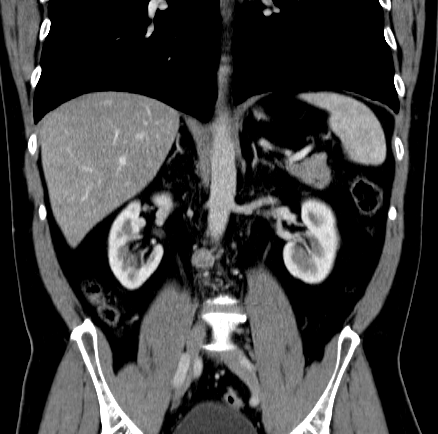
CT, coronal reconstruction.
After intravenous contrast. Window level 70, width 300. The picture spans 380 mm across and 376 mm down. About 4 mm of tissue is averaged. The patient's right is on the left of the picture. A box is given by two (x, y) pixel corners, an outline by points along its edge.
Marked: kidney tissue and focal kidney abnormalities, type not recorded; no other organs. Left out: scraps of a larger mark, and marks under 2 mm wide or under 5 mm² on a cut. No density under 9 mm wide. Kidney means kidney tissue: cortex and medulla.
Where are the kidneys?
Right kidney tissue: in two parts, outline (135, 200) (138, 200) (141, 203) (138, 224) (140, 233) (129, 243) (130, 249) (138, 258) (138, 261) (141, 265) (149, 256) (154, 247) (161, 246) (163, 248) (163, 254) (159, 266) (152, 275) (140, 287) (134, 290) (129, 290) (117, 280) (112, 272) (109, 262) (108, 237) (114, 220) (127, 205) and outline (158, 194) (169, 194) (171, 198) (171, 202) (167, 207) (160, 207) (153, 203) (153, 196). Left kidney tissue: outline (306, 199) (315, 199) (326, 204) (331, 208) (335, 216) (335, 227) (338, 237) (339, 249) (336, 254) (332, 269) (329, 275) (318, 284) (309, 284) (294, 277) (287, 270) (283, 258) (284, 247) (290, 241) (297, 240) (302, 248) (304, 250) (307, 246) (310, 248) (311, 247) (308, 244) (308, 239) (306, 235) (308, 229) (301, 218) (302, 204).
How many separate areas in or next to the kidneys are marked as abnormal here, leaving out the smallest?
None.
No abnormality is recorded in either kidney on this cut.